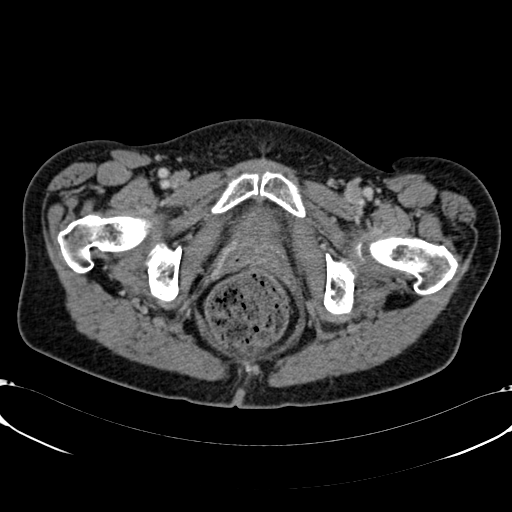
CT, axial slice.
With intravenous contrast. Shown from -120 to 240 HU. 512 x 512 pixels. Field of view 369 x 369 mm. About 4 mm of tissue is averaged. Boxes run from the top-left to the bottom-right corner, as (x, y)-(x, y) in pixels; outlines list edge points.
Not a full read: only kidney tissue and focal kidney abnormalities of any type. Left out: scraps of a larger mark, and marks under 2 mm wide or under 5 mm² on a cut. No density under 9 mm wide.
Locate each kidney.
This slice is about 18 cm below the level of the kidneys and shows no kidney.
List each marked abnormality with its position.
None.